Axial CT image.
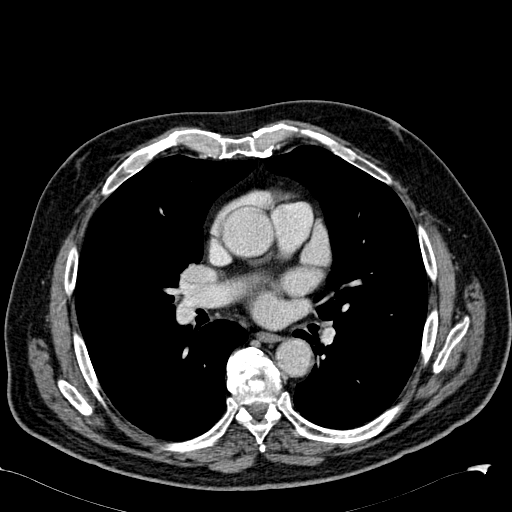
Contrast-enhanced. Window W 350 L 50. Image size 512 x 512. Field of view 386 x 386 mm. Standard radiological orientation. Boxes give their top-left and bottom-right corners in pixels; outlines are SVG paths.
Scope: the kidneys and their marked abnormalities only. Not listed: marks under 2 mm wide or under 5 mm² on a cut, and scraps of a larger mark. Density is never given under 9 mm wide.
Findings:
No kidney is on this slice, which lies about 17 cm above the level of the kidney.